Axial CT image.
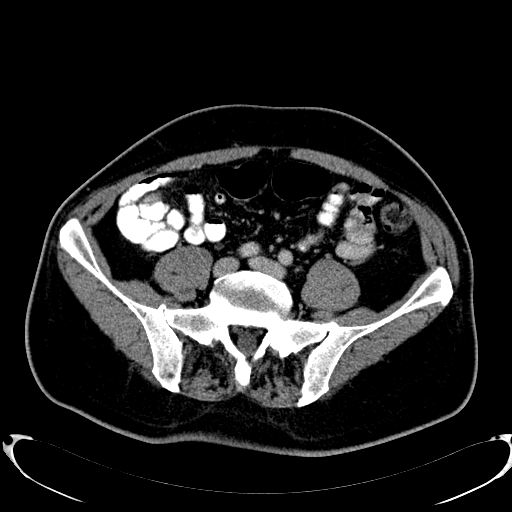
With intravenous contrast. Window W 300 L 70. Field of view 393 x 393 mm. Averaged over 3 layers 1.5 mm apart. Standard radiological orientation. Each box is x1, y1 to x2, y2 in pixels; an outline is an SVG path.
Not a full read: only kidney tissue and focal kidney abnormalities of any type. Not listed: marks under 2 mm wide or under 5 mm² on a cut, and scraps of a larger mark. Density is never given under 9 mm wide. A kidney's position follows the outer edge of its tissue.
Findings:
This slice is about 5 cm below the level of the kidneys and shows no kidney.